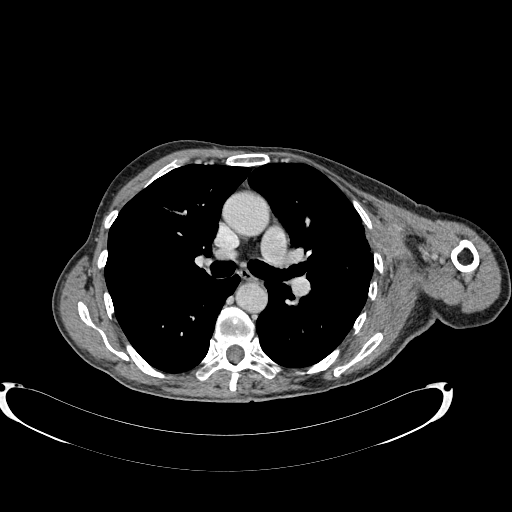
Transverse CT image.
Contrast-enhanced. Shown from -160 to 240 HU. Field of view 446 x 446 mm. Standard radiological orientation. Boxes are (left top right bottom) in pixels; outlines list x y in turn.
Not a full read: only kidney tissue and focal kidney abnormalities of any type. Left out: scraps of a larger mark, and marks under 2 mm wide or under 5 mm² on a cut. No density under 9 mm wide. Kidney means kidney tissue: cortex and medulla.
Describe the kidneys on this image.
This slice is about 18 cm above the level of the kidneys and shows no kidney.